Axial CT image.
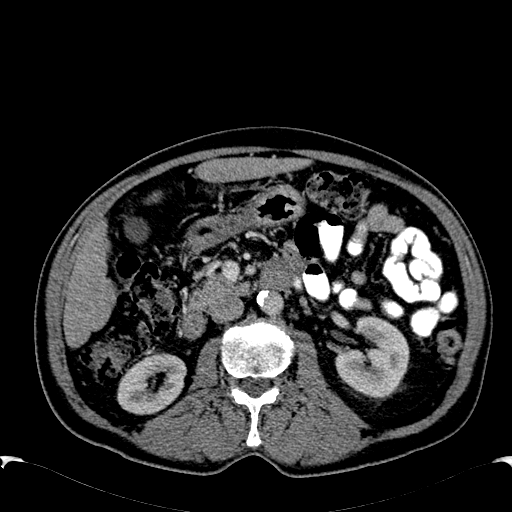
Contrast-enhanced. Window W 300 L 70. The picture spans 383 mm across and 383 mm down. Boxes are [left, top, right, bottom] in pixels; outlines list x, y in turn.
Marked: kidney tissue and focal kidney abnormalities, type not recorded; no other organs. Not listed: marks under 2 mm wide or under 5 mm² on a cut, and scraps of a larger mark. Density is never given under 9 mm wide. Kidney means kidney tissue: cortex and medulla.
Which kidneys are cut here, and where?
The right renal parenchyma is at [116, 353, 188, 417]. Left kidney tissue: [334, 315, 411, 398]; the slice crosses its interpolar region.
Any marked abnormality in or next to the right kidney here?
No. No abnormality is recorded in the right kidney on this cut.
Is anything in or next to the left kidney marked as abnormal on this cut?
No. The left kidney shows no marked abnormality here.